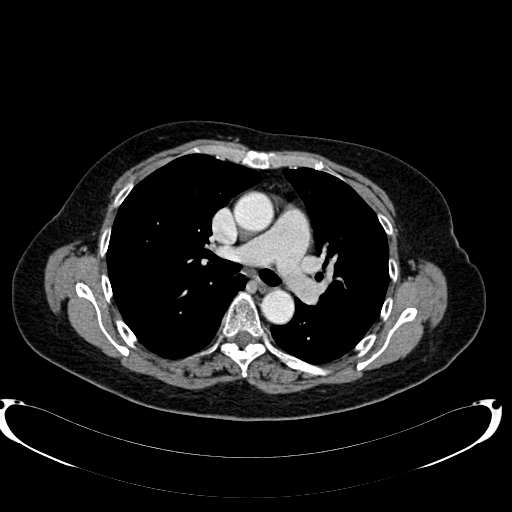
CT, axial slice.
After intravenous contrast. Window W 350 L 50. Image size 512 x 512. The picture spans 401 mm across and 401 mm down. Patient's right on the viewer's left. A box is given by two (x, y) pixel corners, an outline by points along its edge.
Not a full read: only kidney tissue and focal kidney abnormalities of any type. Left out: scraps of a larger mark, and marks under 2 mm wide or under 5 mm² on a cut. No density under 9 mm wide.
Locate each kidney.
No kidney is on this slice, which lies roughly 15 cm above the level of the kidneys.
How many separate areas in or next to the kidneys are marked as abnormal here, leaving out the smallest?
None.